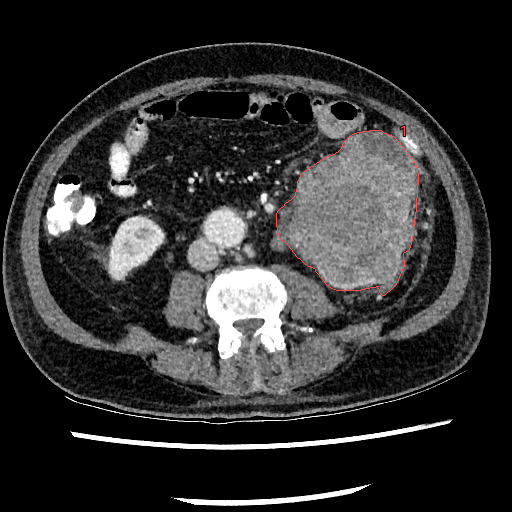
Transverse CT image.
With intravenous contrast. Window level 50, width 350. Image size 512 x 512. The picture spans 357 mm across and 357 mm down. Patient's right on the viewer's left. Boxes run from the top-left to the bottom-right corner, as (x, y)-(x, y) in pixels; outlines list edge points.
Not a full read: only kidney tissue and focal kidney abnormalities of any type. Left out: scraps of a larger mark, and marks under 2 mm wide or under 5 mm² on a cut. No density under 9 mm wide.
Right kidney (106, 215)-(167, 282), at the level of its lower third. Left kidney (277, 182)-(301, 212).
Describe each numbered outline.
1. The left kidney has a focal lesion of 114 x 94 mm, about 60 HU inside.